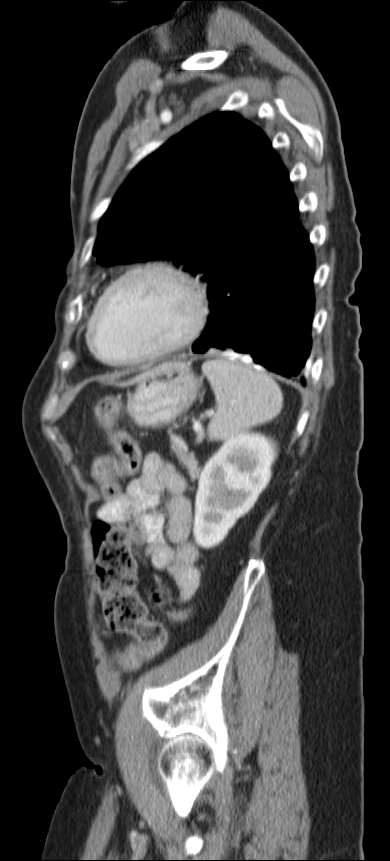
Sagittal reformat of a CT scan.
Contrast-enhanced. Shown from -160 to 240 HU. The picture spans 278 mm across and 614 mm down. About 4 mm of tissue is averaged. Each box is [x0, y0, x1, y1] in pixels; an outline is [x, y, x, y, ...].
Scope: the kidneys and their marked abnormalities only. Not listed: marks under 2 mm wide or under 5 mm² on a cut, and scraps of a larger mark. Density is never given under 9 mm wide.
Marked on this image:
Left kidney [191, 431, 278, 550].
The left kidney shows no marked focal lesion here.